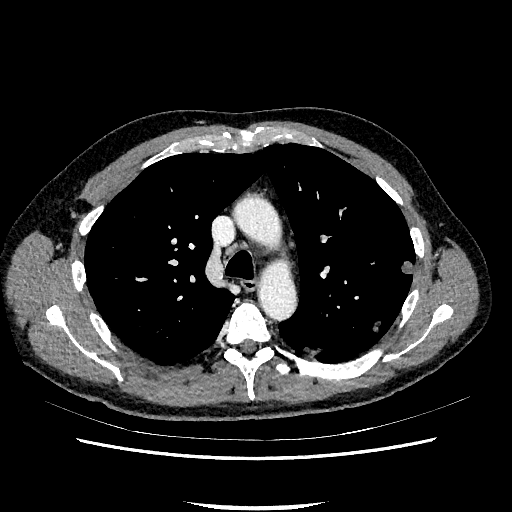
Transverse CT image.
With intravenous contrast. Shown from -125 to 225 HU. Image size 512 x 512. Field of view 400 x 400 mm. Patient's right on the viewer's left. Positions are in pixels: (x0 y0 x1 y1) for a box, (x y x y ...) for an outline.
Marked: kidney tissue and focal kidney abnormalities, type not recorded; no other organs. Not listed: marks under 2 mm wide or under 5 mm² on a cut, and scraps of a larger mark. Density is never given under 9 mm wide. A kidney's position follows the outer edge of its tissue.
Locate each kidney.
No kidney is on this slice, which lies roughly 18 cm above the level of the kidneys.
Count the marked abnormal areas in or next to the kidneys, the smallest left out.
None.